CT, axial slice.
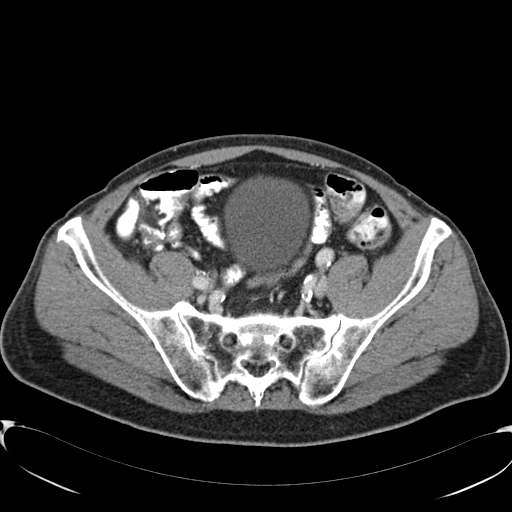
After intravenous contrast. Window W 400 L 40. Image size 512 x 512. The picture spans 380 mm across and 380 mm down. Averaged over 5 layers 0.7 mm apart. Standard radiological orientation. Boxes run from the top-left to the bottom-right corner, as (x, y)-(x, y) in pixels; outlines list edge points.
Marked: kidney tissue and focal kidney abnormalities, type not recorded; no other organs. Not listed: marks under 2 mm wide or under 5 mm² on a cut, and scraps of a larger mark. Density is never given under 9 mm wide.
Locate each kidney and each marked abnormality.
The slice lies below the level of the kidney, by about 10 cm; no kidney tissue is cut.